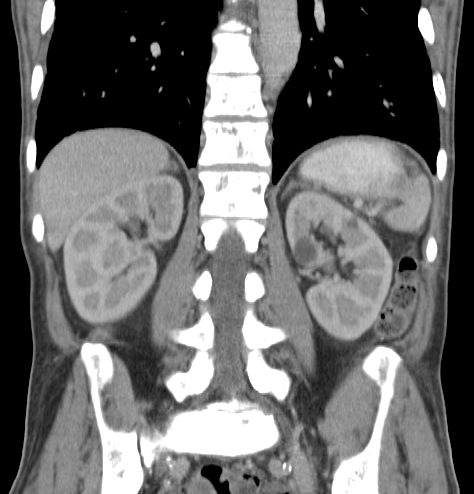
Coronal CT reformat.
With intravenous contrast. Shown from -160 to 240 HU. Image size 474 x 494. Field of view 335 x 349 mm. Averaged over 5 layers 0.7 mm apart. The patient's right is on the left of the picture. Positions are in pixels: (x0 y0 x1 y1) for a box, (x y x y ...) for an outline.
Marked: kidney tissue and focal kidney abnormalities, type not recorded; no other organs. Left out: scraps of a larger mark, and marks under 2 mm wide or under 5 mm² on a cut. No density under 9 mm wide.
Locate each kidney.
The right renal parenchyma is at (62 174 185 326). Left kidney tissue: outline (305 191 314 191 328 195 333 200 353 212 354 216 350 220 346 220 344 222 344 224 350 230 358 230 358 218 361 218 378 235 383 242 388 250 393 263 390 288 380 307 376 319 360 337 352 341 342 341 330 334 313 314 306 301 306 293 308 289 313 286 317 286 322 280 352 280 354 278 353 273 355 266 337 256 338 249 344 246 344 241 336 231 325 223 310 223 309 232 314 236 317 241 324 243 322 247 324 250 330 251 335 257 330 264 332 266 331 269 325 268 320 263 310 263 314 259 316 255 316 251 307 239 302 238 297 243 295 250 292 250 287 237 286 213 293 197).
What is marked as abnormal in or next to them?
Focal abnormality of the right kidney, at (103 262 111 268); under 5 mm on this cut.
The left kidney has a focal abnormality of 19 x 17 mm, medial part, at (291 237 317 266); mean about 5 HU, close to water in density.
12 x 11 mm focal abnormality of the left kidney, lateral part, at (342 214 360 232); about 25 HU inside, lower than the kidney tissue beside it (about 90 HU).